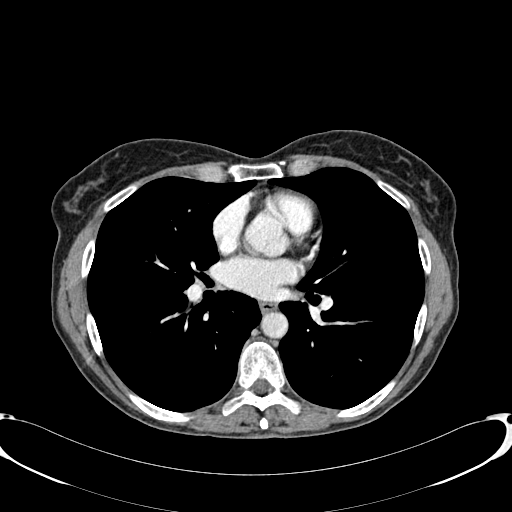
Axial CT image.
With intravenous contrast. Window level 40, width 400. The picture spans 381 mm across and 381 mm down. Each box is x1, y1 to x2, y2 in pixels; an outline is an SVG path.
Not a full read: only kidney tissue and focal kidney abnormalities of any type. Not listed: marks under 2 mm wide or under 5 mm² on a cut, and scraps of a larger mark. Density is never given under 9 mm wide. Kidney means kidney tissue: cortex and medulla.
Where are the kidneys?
The slice lies above the level of the kidneys, by about 12 cm; no kidney tissue is cut.
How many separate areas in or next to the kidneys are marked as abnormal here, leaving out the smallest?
None.